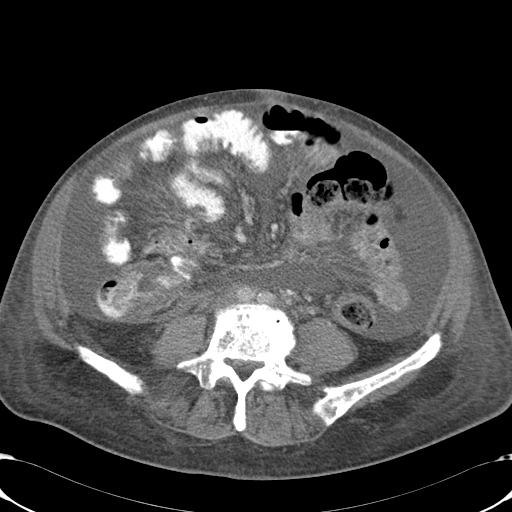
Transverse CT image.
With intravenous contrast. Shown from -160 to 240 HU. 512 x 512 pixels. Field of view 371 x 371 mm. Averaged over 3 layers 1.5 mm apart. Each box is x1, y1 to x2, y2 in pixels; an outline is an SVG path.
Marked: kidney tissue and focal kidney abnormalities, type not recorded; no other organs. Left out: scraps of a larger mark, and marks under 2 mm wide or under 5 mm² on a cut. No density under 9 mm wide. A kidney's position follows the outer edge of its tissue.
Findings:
The slice lies below the level of the kidneys, by less than 3 cm; no kidney tissue is cut.